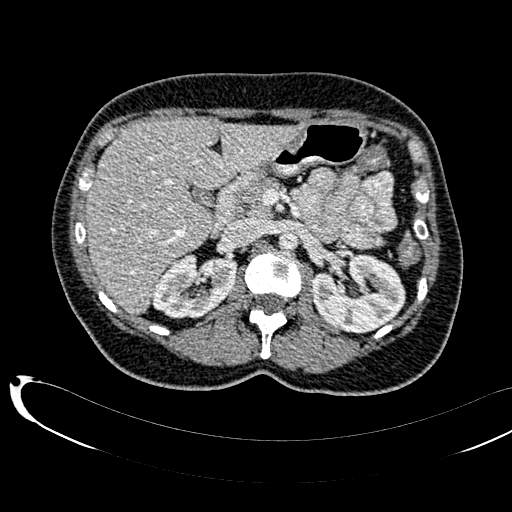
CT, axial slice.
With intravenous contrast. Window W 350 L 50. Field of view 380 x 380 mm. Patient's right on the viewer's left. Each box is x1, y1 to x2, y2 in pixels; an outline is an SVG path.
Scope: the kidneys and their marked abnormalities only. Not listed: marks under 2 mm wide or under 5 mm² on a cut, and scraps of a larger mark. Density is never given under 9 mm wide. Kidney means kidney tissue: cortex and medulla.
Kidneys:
Right kidney x1=153 y1=255 x2=239 y2=320. Left kidney tissue: x1=311 y1=253 x2=407 y2=335, at the level of its mid portion.
No focal abnormality is marked in either kidney on this image.